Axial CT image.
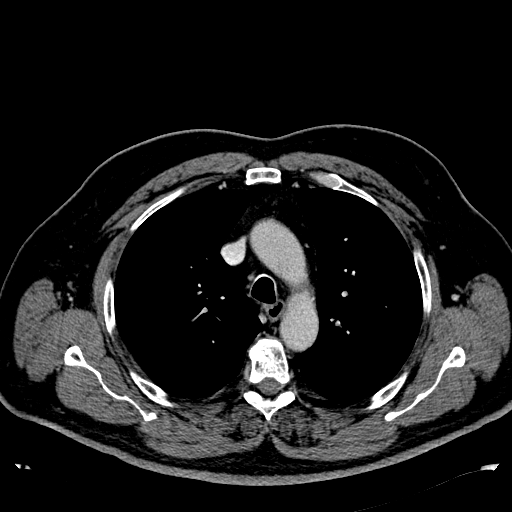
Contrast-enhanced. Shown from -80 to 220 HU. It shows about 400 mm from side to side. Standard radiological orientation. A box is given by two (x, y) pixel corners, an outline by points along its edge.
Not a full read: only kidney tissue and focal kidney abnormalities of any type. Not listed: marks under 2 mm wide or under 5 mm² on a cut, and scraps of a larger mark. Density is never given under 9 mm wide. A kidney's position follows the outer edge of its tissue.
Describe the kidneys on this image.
The slice lies above the level of the kidneys, by about 19 cm; no kidney tissue is cut.